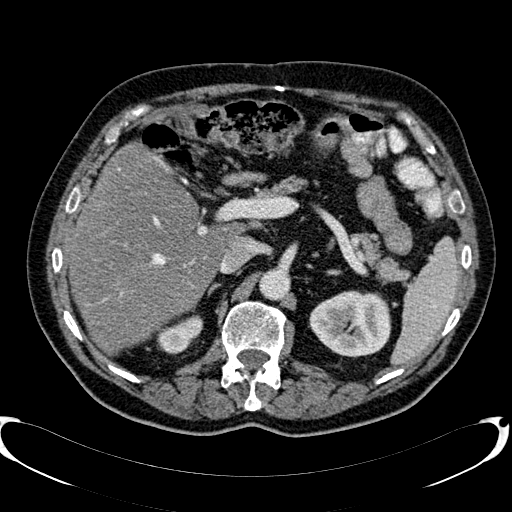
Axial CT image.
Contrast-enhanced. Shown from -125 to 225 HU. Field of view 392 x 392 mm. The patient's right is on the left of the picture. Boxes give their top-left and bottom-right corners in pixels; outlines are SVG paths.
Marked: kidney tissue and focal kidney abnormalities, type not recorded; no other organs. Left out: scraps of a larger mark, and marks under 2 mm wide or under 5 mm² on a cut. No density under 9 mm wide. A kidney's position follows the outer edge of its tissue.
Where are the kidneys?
Right kidney tissue: x1=155 y1=314 x2=204 y2=355, at the level of its upper pole. Left kidney x1=308 y1=289 x2=393 y2=359; the slice crosses its upper pole.
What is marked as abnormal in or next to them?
No focal abnormality is marked in either kidney on this image.